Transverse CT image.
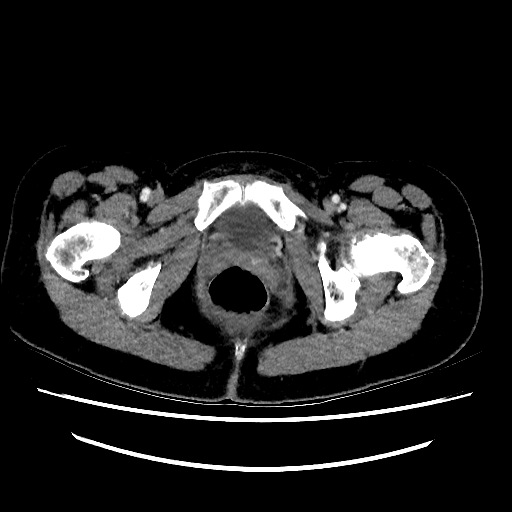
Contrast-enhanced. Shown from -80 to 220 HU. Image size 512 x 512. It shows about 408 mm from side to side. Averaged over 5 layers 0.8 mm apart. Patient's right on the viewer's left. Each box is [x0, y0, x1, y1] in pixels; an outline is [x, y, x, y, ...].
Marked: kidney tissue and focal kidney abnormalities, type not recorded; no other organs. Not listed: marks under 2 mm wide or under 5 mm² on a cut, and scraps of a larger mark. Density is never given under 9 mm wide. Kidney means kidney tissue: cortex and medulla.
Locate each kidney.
This slice is about 21 cm below the level of the kidneys and shows no kidney.
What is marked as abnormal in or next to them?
None.